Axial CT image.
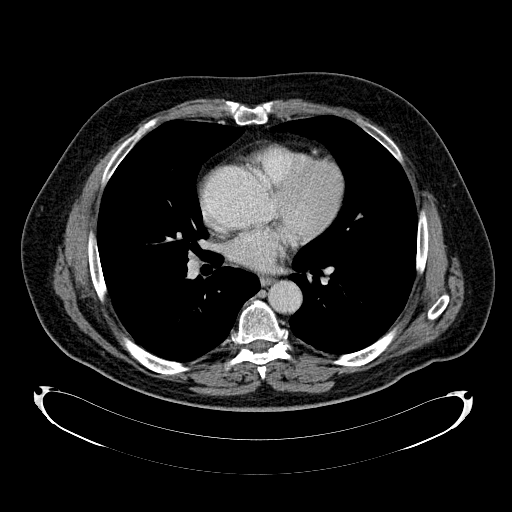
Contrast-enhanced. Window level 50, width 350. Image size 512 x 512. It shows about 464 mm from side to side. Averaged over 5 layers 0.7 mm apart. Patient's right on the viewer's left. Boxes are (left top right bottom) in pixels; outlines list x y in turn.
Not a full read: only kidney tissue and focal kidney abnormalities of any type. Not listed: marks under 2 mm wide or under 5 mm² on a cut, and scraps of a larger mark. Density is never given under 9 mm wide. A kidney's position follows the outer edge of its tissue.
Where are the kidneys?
No kidney is on this slice, which lies about 13 cm above the level of the kidneys.
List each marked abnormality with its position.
None.